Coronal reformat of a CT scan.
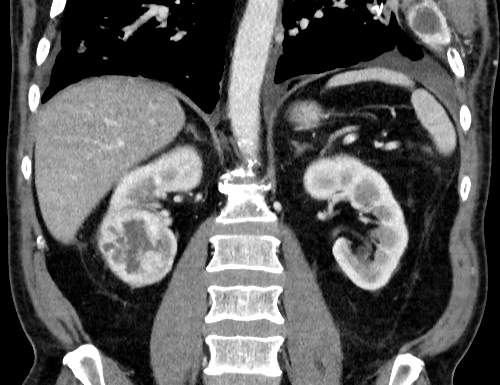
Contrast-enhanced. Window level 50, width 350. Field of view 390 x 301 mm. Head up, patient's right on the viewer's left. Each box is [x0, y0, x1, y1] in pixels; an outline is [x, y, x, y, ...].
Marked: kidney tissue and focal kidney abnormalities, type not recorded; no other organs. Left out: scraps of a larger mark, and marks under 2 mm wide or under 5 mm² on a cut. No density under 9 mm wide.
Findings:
Right kidney tissue: outline [180, 147, 187, 147, 196, 152, 201, 161, 201, 177, 197, 187, 190, 192, 162, 190, 146, 203, 148, 207, 155, 209, 158, 214, 156, 218, 169, 225, 177, 242, 175, 257, 169, 272, 161, 280, 154, 284, 146, 286, 134, 286, 118, 276, 105, 264, 105, 257, 101, 251, 98, 236, 100, 227, 109, 208, 111, 198, 120, 181, 129, 173, 150, 164, 160, 157]. Left kidney tissue: outline [339, 156, 354, 158, 378, 172, 384, 178, 393, 196, 399, 204, 407, 228, 407, 247, 399, 260, 397, 268, 394, 271, 388, 283, 381, 289, 374, 292, 359, 288, 347, 277, 336, 262, 333, 254, 333, 247, 335, 241, 339, 238, 343, 238, 349, 242, 354, 253, 362, 255, 368, 260, 372, 260, 375, 257, 376, 250, 380, 242, 379, 240, 373, 234, 379, 225, 379, 220, 373, 213, 360, 211, 353, 207, 343, 192, 337, 192, 327, 199, 315, 199, 308, 194, 304, 186, 304, 175, 309, 166, 321, 159, 333, 159].
Focal abnormality of the right kidney, lower pole, 52 x 43 mm, outline [132, 219, 138, 221, 142, 220, 144, 222, 147, 234, 153, 244, 162, 244, 171, 247, 169, 250, 164, 249, 159, 251, 150, 250, 143, 254, 141, 252, 140, 256, 136, 259, 140, 261, 139, 266, 141, 273, 128, 274, 126, 271, 127, 266, 125, 264, 114, 262, 112, 260, 115, 253, 114, 250, 111, 249, 105, 251, 104, 244, 112, 243, 117, 238, 123, 236, 124, 223]; attenuation near 35 HU, lower than the kidney tissue beside it (about 140 HU).
No focal abnormality is recorded in the left kidney on this cut.